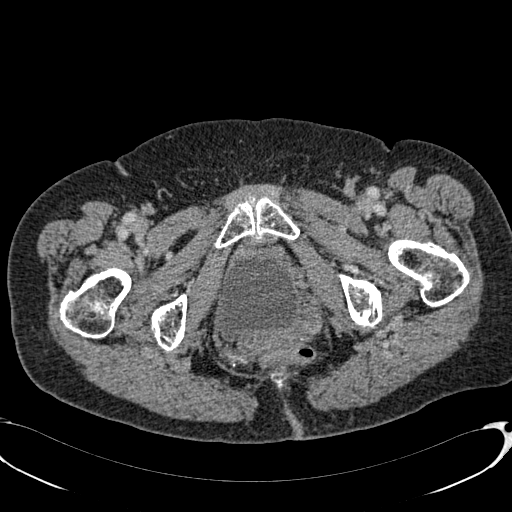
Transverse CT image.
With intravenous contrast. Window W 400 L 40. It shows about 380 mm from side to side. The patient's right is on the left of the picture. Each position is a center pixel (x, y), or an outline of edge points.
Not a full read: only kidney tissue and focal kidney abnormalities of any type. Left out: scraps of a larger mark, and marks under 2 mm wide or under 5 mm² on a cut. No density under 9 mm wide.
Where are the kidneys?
The slice lies below the level of the kidneys, by about 15 cm; no kidney tissue is cut.
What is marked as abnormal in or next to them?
None.